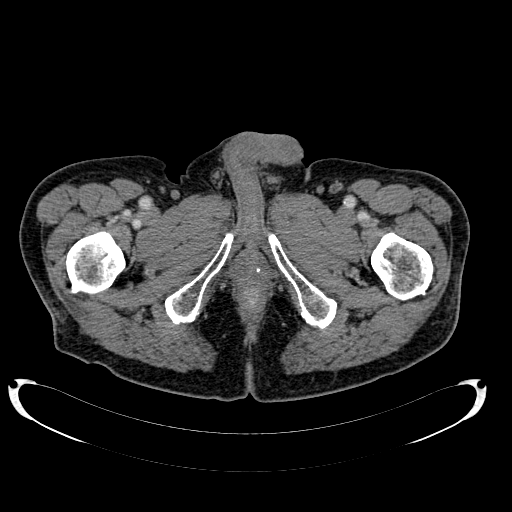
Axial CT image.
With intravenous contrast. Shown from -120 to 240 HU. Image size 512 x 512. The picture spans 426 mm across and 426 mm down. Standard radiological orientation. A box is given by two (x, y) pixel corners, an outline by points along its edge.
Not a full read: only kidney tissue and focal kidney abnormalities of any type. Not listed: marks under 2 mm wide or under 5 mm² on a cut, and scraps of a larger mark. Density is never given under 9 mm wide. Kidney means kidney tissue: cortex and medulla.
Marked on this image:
This slice is about 22 cm below the level of the kidneys and shows no kidney.